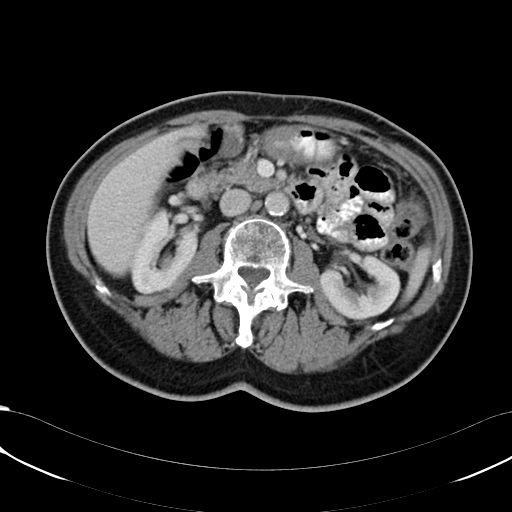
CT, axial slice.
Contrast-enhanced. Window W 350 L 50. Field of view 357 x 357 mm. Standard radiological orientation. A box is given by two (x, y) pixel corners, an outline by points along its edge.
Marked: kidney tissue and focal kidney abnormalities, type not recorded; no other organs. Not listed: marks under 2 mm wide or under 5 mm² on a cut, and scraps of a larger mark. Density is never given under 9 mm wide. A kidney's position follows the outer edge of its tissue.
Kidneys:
Right kidney (130, 207)-(200, 295). The left renal parenchyma is at (321, 255)-(402, 322), cut through its middle third.
No focal lesion is recorded in either kidney on this cut.